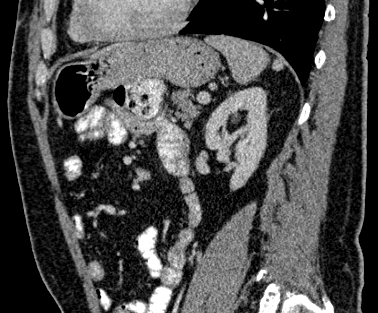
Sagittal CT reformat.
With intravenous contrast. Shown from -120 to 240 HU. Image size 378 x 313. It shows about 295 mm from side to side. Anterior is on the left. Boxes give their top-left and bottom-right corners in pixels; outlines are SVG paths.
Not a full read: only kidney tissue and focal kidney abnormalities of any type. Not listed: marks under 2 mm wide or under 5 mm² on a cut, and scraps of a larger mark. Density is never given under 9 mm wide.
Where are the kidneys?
The left renal parenchyma is at x1=204 y1=85 x2=269 y2=192.
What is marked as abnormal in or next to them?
The left kidney shows no marked focal lesion here.